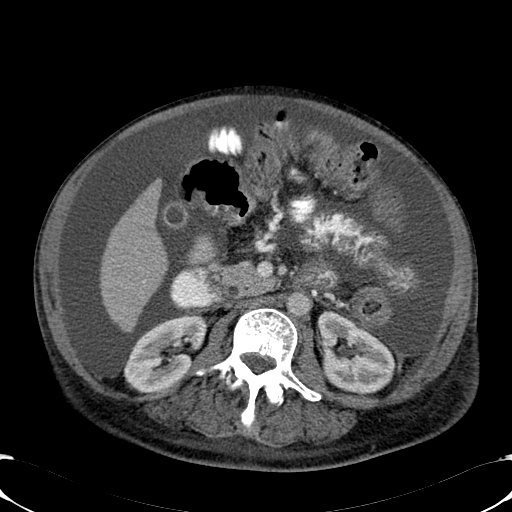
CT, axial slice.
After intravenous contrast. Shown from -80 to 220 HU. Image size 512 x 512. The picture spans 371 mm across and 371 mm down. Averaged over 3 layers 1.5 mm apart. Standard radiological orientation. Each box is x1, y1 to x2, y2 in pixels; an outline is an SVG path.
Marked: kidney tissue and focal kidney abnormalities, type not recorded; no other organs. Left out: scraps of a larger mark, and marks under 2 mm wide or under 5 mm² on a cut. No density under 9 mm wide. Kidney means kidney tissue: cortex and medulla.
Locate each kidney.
Right kidney x1=122 y1=314 x2=209 y2=397, at the level of its middle third. Left kidney x1=317 y1=310 x2=397 y2=394.
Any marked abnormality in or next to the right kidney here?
No. No focal abnormality is recorded in the right kidney on this cut.
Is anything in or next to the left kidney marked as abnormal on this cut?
No. No focal abnormality is recorded in the left kidney on this cut.